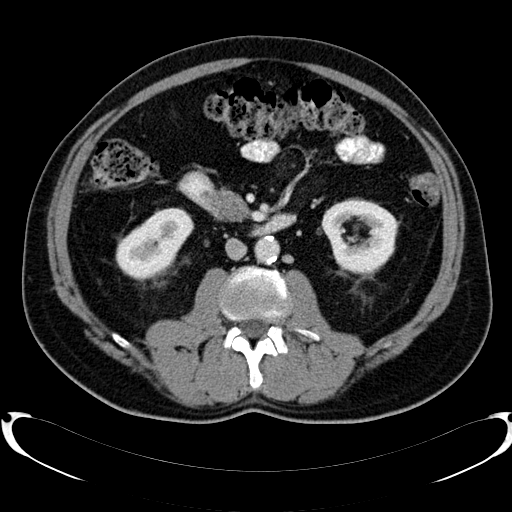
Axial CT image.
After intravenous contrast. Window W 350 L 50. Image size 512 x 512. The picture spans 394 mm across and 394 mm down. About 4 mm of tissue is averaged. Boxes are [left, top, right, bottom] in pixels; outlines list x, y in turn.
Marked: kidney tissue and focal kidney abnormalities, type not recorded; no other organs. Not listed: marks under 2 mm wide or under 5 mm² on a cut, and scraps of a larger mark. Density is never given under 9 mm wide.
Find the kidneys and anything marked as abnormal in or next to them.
Right kidney tissue: outline [169, 208, 179, 208, 189, 216, 193, 224, 189, 236, 176, 253, 173, 260, 165, 268, 143, 279, 130, 277, 119, 267, 117, 263, 117, 249, 121, 242, 128, 234, 153, 215]; the slice crosses its lower pole. Left kidney tissue: outline [346, 201, 363, 201, 371, 203, 384, 210, 395, 219, 396, 240, 393, 252, 388, 260, 373, 271, 356, 272, 344, 269, 336, 260, 333, 254, 332, 244, 323, 229, 322, 221, 328, 210, 336, 206, 337, 204].
No focal abnormality is marked in either kidney on this image.